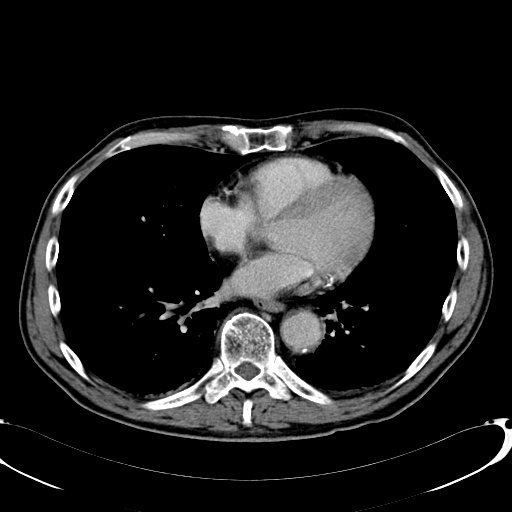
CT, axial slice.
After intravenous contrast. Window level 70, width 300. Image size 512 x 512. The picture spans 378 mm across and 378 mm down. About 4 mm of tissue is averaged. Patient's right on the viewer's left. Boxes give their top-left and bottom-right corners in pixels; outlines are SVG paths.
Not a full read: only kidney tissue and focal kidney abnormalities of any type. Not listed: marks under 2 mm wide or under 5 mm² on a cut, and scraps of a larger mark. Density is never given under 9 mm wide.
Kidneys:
The slice lies above the level of the kidneys, by roughly 11 cm; no kidney tissue is cut.